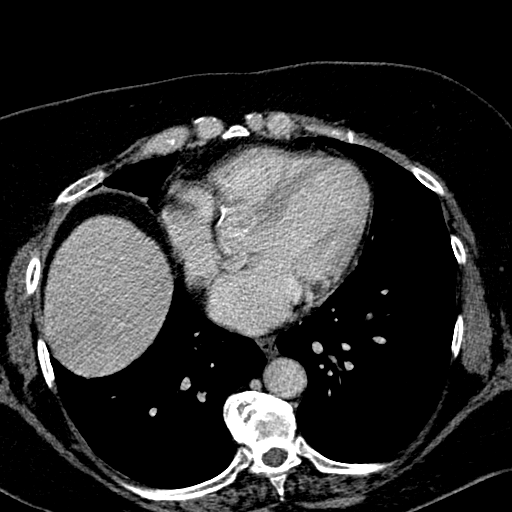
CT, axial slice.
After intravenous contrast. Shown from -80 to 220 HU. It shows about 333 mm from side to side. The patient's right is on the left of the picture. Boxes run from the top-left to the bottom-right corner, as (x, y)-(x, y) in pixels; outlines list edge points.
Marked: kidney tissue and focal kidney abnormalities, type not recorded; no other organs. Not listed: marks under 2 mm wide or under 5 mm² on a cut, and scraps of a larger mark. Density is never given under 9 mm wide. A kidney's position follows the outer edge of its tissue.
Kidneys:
No kidney is on this slice, which lies roughly 9 cm above the level of the kidneys.